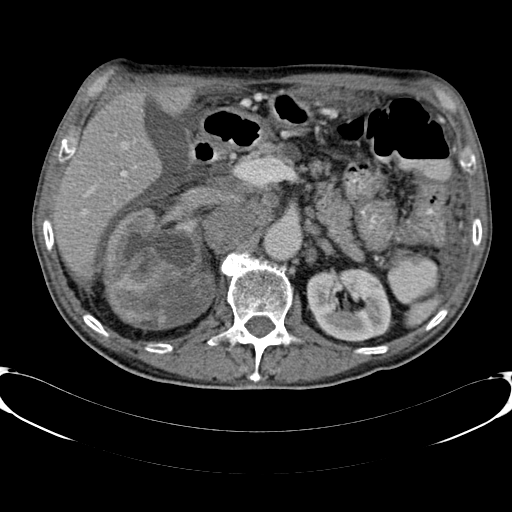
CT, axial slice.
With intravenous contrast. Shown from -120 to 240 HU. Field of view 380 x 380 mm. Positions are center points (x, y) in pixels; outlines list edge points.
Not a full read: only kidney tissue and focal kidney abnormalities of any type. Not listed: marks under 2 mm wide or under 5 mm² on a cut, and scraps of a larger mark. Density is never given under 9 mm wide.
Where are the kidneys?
Right kidney tissue: outline (139, 209) (149, 209) (154, 213) (154, 230) (150, 240) (146, 242) (144, 245) (145, 247) (151, 254) (138, 259) (129, 267) (120, 285) (119, 296) (124, 305) (143, 324) (154, 326) (159, 328) (158, 330) (143, 330) (145, 329) (135, 327) (133, 324) (126, 321) (113, 309) (107, 298) (105, 272) (103, 272) (102, 266) (102, 254) (111, 233) (123, 218). Left kidney tissue: outline (349, 269) (363, 269) (375, 276) (382, 285) (387, 296) (388, 305) (391, 308) (391, 324) (390, 322) (388, 329) (385, 333) (376, 337) (369, 338) (365, 341) (345, 341) (331, 337) (317, 325) (309, 307) (307, 287) (312, 277) (317, 274) (335, 274) (339, 280) (341, 275) (345, 271) (352, 270).
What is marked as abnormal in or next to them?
- The right kidney has a focal abnormality of 72 x 57 mm, outline (149, 254) (158, 255) (166, 261) (179, 266) (187, 266) (195, 262) (202, 261) (212, 270) (214, 296) (208, 306) (200, 314) (175, 327) (160, 329) (153, 326) (142, 324) (124, 306) (119, 297) (120, 284) (129, 266) (137, 259); attenuation near 40 HU, close to the kidney tissue beside it (about 50 HU).